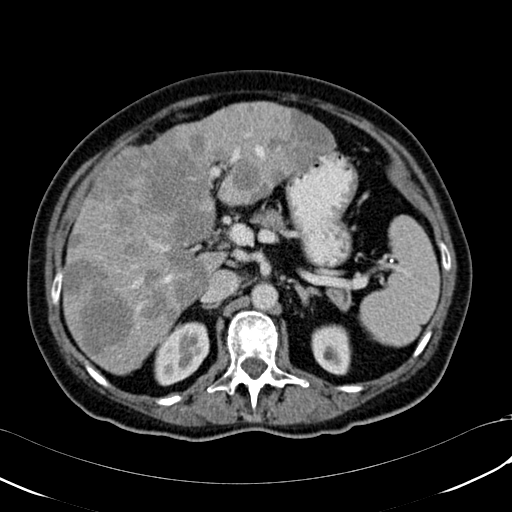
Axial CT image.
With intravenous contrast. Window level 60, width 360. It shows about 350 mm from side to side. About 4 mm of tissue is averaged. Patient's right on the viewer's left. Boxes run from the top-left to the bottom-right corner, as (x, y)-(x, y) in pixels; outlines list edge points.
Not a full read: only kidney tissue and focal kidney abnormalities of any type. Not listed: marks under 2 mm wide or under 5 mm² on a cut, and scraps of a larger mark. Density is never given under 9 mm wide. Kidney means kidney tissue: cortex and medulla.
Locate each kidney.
Right kidney tissue: outline (188, 322) (201, 323) (207, 329) (209, 341) (208, 355) (203, 360) (200, 367) (195, 373) (169, 386) (162, 386) (160, 385) (155, 375) (154, 369) (154, 360) (160, 345) (171, 333) (183, 324), cut through its upper third. Left kidney tissue: outline (325, 326) (336, 326) (341, 328) (349, 336) (348, 344) (351, 353) (351, 362) (350, 368) (346, 374) (336, 375) (329, 372) (324, 369) (314, 357) (313, 335) (319, 329); the slice crosses its upper third.
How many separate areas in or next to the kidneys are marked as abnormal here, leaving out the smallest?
None.
No abnormality is recorded in either kidney on this cut.